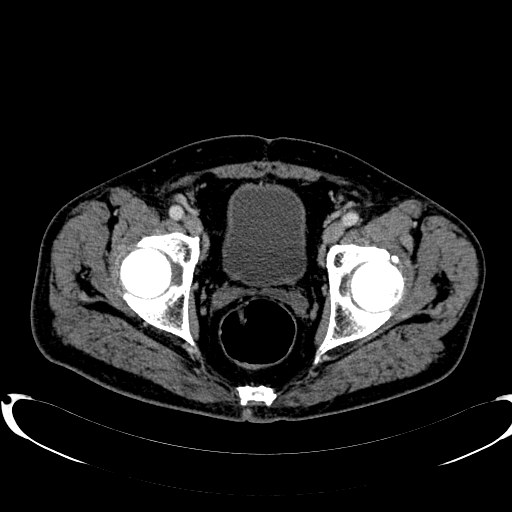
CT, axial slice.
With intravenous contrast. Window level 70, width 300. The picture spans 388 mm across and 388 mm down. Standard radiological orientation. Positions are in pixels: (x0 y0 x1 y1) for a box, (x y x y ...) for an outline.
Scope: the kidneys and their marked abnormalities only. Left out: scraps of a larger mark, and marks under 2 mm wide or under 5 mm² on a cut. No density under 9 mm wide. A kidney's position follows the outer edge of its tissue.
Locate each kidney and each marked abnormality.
No kidney is on this slice, which lies roughly 14 cm below the level of the kidneys.